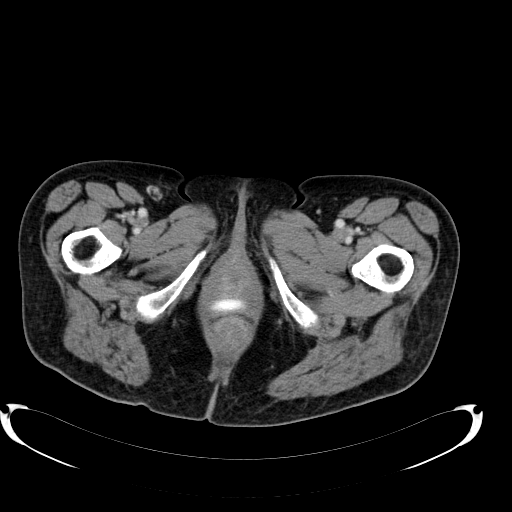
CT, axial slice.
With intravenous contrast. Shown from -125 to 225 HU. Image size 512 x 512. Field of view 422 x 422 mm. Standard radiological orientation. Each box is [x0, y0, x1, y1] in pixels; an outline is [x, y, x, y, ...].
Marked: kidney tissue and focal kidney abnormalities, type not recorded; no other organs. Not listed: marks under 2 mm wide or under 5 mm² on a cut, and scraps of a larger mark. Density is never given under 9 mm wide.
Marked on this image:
The slice lies below the level of the kidneys, by about 24 cm; no kidney tissue is cut.